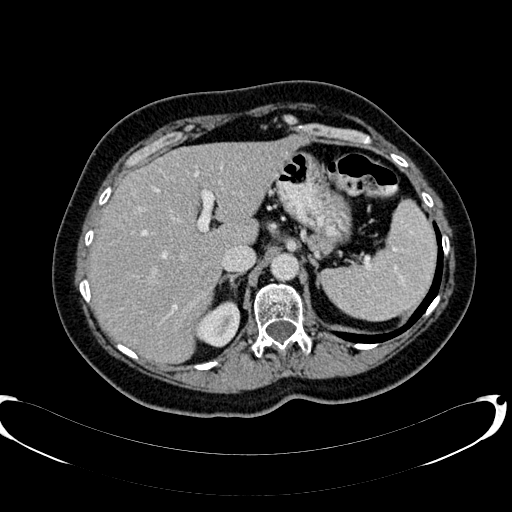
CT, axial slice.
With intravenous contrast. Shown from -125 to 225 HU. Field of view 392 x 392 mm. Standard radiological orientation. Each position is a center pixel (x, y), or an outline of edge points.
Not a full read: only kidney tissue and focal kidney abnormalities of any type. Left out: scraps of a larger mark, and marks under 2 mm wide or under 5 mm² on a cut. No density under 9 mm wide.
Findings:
Right kidney tissue: outline (230, 302) (235, 304) (240, 314) (240, 323) (238, 329) (236, 331) (235, 336) (225, 346) (213, 346) (199, 336) (199, 334) (197, 333) (197, 328) (199, 327) (202, 319) (209, 312) (215, 310) (222, 304), at the level of its upper pole. No left kidney on this image.
No abnormality is recorded in the right kidney on this cut.